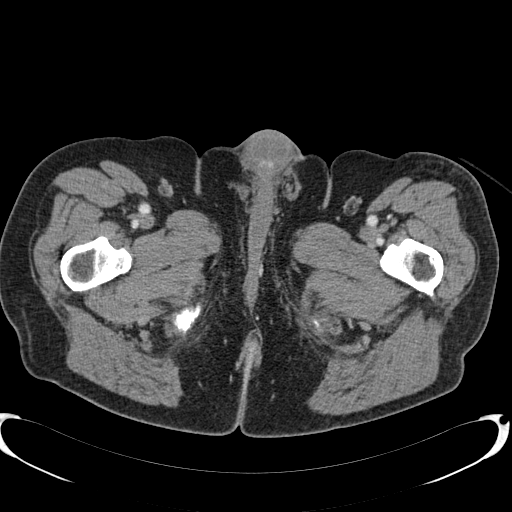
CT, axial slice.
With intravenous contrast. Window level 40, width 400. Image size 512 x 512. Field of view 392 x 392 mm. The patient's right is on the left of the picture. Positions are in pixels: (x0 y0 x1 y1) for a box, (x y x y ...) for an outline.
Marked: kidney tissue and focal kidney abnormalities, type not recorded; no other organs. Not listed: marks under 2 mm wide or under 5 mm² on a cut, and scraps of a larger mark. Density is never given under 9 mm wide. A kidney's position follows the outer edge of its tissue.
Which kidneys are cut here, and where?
The slice lies below the level of the kidneys, by about 22 cm; no kidney tissue is cut.
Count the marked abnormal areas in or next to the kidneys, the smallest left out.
None.